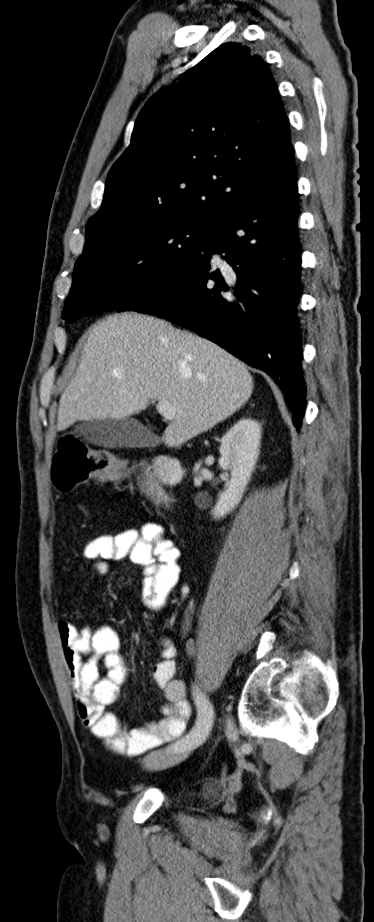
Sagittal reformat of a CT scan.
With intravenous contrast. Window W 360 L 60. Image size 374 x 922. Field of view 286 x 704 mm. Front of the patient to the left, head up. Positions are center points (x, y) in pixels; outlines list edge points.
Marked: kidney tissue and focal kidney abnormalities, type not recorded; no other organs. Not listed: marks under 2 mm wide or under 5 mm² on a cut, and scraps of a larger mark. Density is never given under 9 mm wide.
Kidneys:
Right kidney tissue: outline (243, 417) (253, 419) (260, 424) (261, 432) (259, 457) (238, 506) (224, 516) (214, 517) (213, 509) (221, 493) (226, 488) (226, 485) (231, 477) (230, 472) (228, 470) (223, 469) (220, 465) (221, 438) (234, 424).
The right kidney shows no marked lesion here.